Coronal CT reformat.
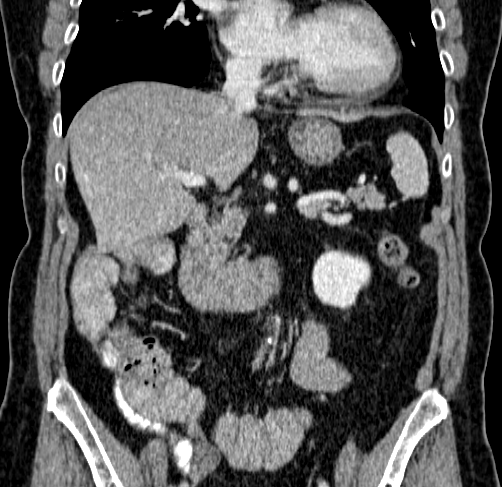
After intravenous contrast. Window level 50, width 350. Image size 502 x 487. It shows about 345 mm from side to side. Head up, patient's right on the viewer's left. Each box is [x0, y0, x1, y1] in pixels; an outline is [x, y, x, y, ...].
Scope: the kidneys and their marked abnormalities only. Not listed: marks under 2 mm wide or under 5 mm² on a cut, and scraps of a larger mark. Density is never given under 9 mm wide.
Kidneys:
The right kidney is not seen on this cut. Left kidney tissue: [311, 249, 375, 310].
The left kidney shows no marked focal abnormality here.